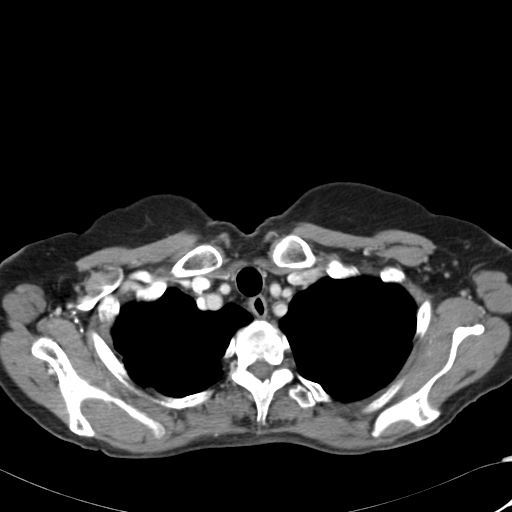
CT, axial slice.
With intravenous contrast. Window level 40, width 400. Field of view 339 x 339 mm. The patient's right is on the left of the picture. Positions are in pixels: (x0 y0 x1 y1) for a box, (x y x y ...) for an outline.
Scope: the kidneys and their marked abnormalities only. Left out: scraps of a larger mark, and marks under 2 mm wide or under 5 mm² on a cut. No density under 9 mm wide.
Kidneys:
No kidney is on this slice, which lies roughly 24 cm above the level of the kidney.